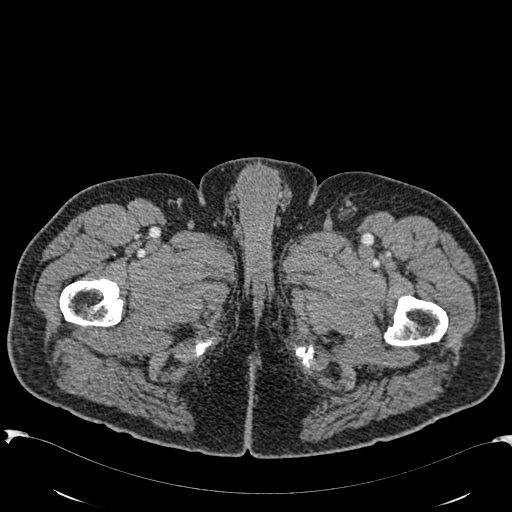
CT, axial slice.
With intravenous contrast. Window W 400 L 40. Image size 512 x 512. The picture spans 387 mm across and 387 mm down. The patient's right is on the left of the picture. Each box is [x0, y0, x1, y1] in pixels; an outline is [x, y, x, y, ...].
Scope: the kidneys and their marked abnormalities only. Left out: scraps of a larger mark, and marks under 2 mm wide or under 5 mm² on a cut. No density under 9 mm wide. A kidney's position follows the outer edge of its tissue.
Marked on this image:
The slice lies below the level of the kidneys, by roughly 25 cm; no kidney tissue is cut.